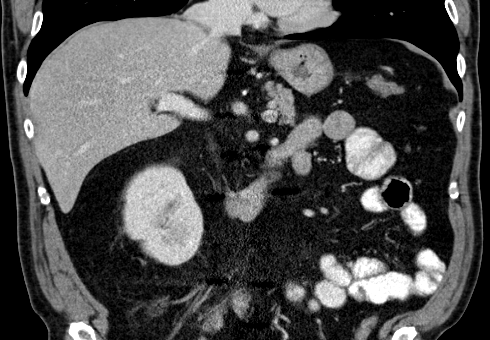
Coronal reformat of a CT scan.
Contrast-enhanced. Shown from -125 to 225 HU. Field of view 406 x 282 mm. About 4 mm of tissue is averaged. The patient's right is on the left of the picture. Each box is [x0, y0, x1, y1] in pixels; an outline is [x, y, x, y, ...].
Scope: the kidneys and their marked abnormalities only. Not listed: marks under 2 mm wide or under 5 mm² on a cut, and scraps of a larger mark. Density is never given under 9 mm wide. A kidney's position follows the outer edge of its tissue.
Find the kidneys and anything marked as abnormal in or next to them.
Right kidney [121, 165, 204, 268]. The left kidney is not seen on this cut.
No lesion is recorded in the right kidney on this cut.